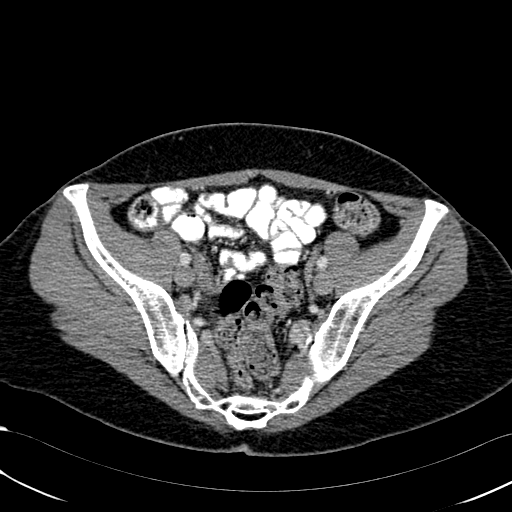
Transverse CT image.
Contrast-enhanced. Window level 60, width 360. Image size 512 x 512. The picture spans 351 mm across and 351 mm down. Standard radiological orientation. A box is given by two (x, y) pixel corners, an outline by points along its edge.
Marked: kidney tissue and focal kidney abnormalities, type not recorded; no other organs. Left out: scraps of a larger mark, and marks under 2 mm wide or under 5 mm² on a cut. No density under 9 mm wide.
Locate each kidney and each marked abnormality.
This slice is about 10 cm below the level of the kidneys and shows no kidney.